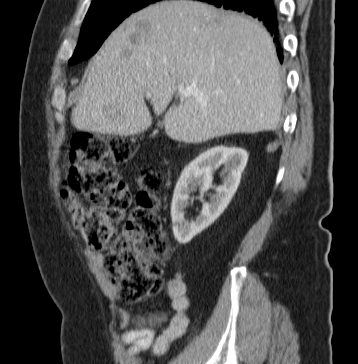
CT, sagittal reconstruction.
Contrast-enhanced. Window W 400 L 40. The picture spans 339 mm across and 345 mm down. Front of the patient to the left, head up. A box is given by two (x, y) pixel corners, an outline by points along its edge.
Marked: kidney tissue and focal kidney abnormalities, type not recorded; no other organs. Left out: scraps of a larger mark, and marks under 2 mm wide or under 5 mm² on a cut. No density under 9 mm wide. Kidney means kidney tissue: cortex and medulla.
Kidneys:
Right kidney (169, 142)-(250, 246).
Focal lesion of the right kidney, anterior lower pole, 0.5 x 0.3 cm, at (171, 221)-(178, 227). Right renal focal lesion, at (234, 159)-(241, 166); seen only at its margin on this cut.
Summary: two marked focal lesions.